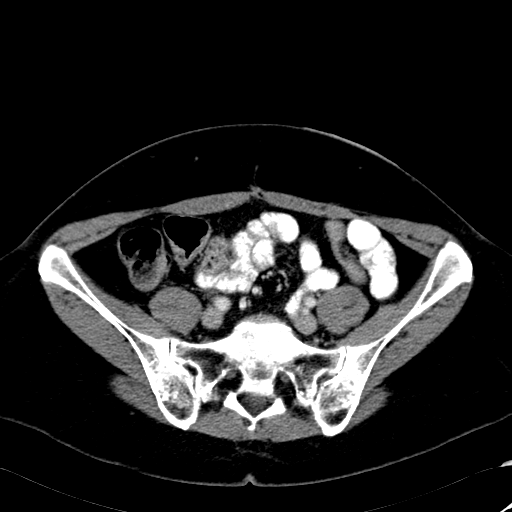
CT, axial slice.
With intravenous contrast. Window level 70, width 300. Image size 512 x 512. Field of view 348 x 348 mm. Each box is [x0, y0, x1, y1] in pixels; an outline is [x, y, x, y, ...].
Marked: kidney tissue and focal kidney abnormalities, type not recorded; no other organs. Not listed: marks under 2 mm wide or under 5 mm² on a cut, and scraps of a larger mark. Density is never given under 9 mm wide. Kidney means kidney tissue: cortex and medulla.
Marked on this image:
No kidney is on this slice, which lies roughly 3 cm below the level of the kidneys.